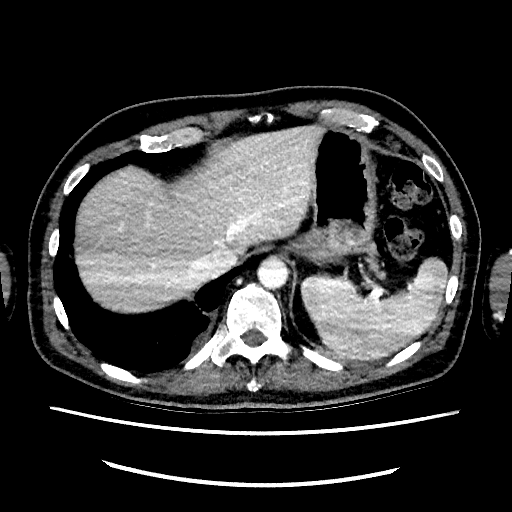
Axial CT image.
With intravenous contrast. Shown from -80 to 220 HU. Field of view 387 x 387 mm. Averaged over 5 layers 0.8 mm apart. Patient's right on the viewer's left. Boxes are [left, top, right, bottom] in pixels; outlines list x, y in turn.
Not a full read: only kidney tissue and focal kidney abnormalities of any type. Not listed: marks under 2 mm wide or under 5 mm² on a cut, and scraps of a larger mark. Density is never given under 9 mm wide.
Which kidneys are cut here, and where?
This slice is roughly 3 cm above the level of the kidney and shows no kidney.
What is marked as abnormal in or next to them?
None.